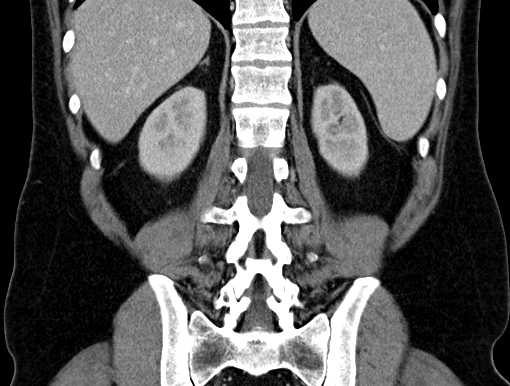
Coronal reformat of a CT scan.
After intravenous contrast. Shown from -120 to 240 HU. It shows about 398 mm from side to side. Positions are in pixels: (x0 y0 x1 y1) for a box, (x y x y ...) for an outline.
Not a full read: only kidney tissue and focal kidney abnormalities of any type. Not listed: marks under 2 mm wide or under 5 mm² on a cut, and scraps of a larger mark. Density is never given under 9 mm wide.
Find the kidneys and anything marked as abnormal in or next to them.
Right kidney (138 85 208 179). The left renal parenchyma is at (311 81 370 178).
No abnormality is recorded in either kidney on this cut.